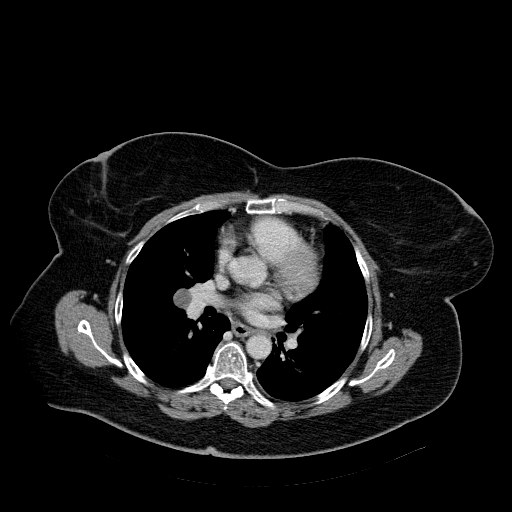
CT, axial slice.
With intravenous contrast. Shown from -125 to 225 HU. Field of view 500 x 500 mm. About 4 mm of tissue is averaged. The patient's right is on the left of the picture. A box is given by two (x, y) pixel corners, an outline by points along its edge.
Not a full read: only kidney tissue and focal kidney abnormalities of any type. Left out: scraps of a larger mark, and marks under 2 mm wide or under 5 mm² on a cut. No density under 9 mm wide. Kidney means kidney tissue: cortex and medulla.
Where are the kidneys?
No kidney is on this slice, which lies roughly 14 cm above the level of the kidneys.
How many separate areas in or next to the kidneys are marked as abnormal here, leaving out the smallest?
None.